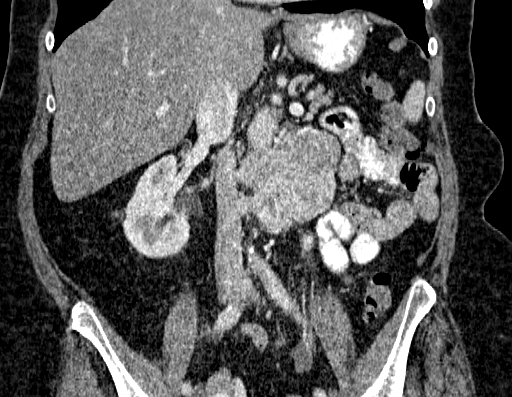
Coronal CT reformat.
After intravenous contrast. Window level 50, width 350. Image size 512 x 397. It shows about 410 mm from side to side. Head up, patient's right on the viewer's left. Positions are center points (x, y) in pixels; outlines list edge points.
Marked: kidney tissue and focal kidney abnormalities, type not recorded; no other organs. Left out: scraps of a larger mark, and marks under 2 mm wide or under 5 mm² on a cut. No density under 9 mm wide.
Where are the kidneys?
Right kidney tissue: outline (169, 153) (176, 156) (176, 175) (173, 171) (166, 187) (166, 197) (168, 202) (169, 201) (171, 187) (171, 204) (169, 217) (173, 221) (176, 217) (184, 215) (186, 217) (187, 229) (190, 234) (185, 239) (182, 246) (175, 253) (167, 257) (148, 257) (132, 244) (125, 233) (126, 208) (129, 202) (131, 201) (132, 195) (135, 192) (139, 181) (155, 163). There is no left kidney.
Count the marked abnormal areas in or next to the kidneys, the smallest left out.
None to list on this cut.